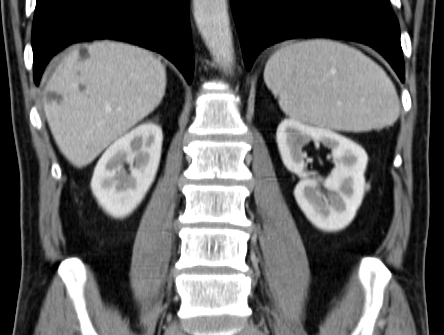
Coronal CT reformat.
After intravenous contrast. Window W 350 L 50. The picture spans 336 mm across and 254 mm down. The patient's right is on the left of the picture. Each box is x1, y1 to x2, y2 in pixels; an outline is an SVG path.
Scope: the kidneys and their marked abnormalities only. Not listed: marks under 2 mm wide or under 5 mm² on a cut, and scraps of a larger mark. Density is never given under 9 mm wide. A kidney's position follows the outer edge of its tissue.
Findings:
The right renal parenchyma is at x1=89 y1=119 x2=165 y2=221. Left kidney tissue: x1=274 y1=117 x2=370 y2=234.
No focal abnormality is marked in the right kidney on this image.